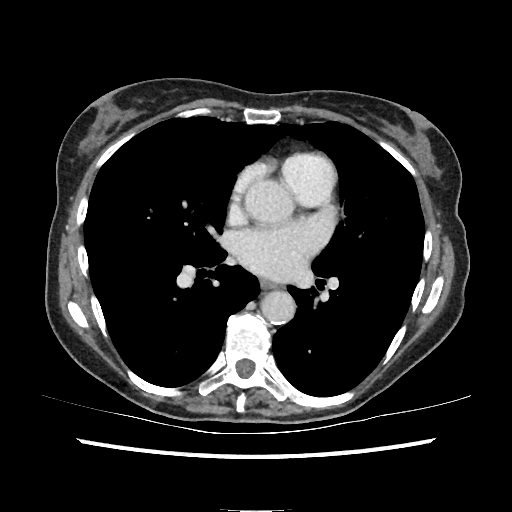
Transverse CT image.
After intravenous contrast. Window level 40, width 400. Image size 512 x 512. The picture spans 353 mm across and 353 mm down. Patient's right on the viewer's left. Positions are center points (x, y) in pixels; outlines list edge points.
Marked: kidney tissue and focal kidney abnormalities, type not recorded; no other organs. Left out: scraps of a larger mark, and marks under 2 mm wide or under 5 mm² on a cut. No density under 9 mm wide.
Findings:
No kidney is on this slice, which lies roughly 12 cm above the level of the kidneys.